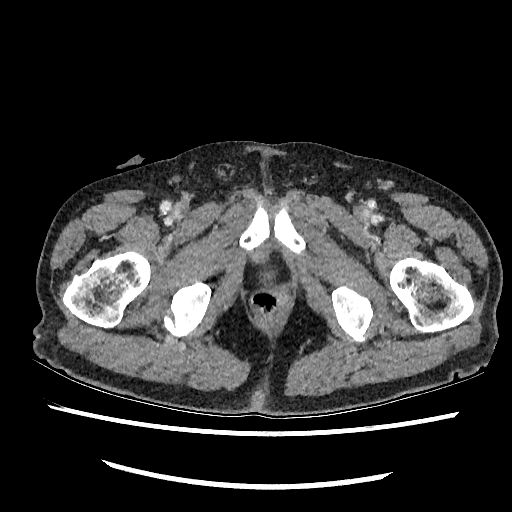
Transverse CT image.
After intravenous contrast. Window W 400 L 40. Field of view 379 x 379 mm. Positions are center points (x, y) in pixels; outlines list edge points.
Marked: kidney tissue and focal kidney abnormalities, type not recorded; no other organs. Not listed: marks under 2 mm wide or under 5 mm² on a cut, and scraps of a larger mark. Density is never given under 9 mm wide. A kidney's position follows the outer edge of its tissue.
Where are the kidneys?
No kidney is on this slice, which lies roughly 22 cm below the level of the kidneys.
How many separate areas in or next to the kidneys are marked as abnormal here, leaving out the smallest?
None.